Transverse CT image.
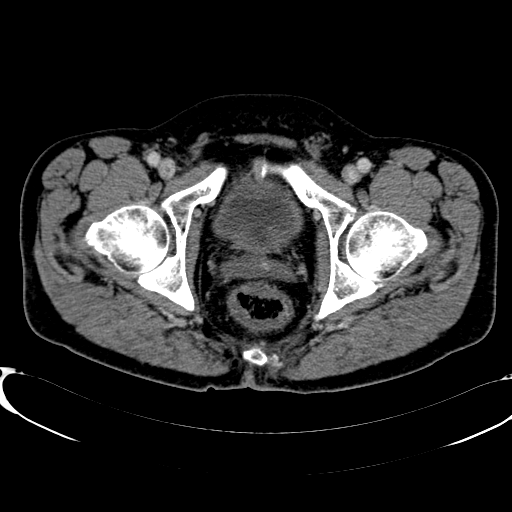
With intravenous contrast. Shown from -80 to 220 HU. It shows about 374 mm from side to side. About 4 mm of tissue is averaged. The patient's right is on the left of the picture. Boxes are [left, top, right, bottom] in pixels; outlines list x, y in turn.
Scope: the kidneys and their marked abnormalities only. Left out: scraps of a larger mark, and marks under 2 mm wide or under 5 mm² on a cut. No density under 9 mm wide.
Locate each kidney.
No kidney is on this slice, which lies about 20 cm below the level of the kidneys.
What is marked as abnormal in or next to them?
None.